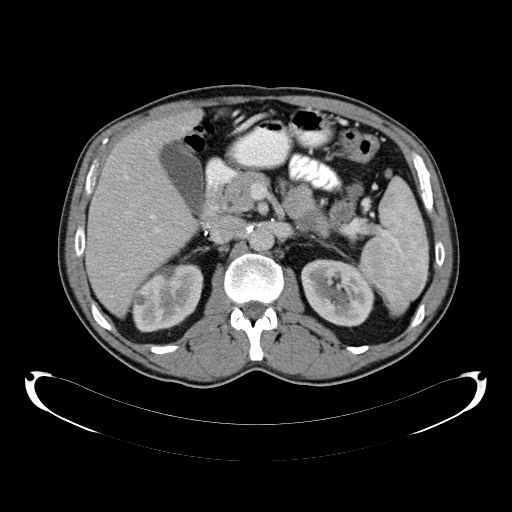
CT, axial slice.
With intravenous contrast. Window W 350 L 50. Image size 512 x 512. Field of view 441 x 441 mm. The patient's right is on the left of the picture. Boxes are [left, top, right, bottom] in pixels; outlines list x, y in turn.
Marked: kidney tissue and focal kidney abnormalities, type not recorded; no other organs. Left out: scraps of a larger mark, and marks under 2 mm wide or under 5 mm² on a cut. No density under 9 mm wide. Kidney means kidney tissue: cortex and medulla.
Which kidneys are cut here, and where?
Right kidney tissue: outline [183, 265, 196, 266, 200, 269, 202, 273, 203, 280, 201, 296, 196, 308, 192, 313, 190, 313, 178, 324, 167, 327, 166, 329, 140, 331, 136, 326, 134, 319, 134, 304, 142, 305, 146, 302, 146, 299, 144, 295, 142, 293, 139, 293, 138, 290, 154, 274, 160, 275, 165, 279, 170, 279, 176, 273, 174, 271, 175, 267]; the slice crosses its upper pole. Left kidney tissue: outline [316, 260, 333, 260, 344, 262, 345, 264, 351, 265, 359, 269, 360, 273, 365, 277, 370, 287, 372, 288, 374, 294, 373, 309, 365, 322, 360, 325, 354, 326, 334, 324, 320, 316, 311, 307, 304, 293, 302, 271, 303, 268, 310, 262]; the slice crosses its upper pole.
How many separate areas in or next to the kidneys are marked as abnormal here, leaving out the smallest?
Two.
The right kidney has a lesion of 1.2 x 1.1 cm, lateral part, at [132, 291, 147, 306]; mean about 45 HU, lower than the kidney tissue beside it (about 105 HU).
1.6 x 1.1 cm lesion of the right kidney, anterior part, at [156, 265, 177, 280]; attenuation near 30 HU, darker than the nearby kidney tissue (about 110 HU).
No focal abnormality is marked in the left kidney on this image.